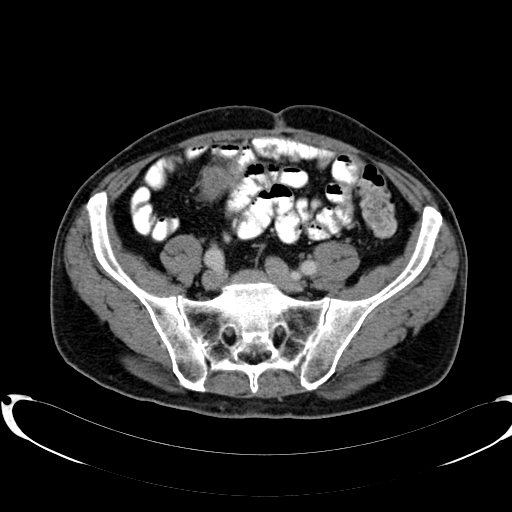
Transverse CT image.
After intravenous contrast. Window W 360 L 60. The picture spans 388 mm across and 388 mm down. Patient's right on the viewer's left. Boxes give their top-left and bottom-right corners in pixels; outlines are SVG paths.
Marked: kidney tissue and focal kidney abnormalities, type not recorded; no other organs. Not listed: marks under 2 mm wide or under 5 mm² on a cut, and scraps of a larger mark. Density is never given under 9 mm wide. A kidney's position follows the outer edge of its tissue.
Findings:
This slice is roughly 6 cm below the level of the kidneys and shows no kidney.